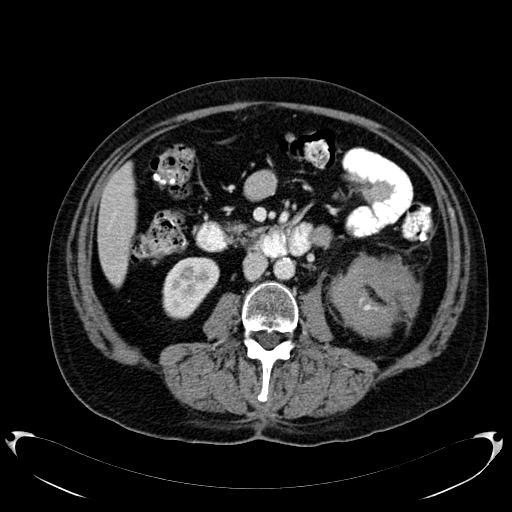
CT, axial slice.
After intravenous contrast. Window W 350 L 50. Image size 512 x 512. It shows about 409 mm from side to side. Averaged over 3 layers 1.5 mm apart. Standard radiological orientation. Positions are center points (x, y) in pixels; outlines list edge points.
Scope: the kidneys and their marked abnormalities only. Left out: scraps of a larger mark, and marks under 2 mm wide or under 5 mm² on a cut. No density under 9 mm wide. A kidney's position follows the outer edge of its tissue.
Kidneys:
Right kidney tissue: outline (187, 258) (205, 258) (213, 260) (218, 265) (220, 275) (218, 282) (209, 291) (194, 312) (187, 318) (177, 319) (170, 317) (166, 313) (164, 308) (163, 289) (166, 275) (180, 260); the slice crosses its lower pole. No left kidney tissue is outlined on this cut, only the abnormality.
| Finding | Site and notes | Size | Density | Location |
|---|---|---|---|---|
| abnormality, left kidney | - | 71 x 64 mm | mean about 50 HU | outline (360, 256) (370, 256) (377, 260) (383, 261) (389, 260) (392, 258) (399, 260) (419, 284) (420, 295) (416, 310) (410, 314) (400, 312) (394, 318) (390, 326) (389, 332) (383, 336) (371, 337) (359, 333) (346, 322) (335, 307) (331, 297) (332, 288) (347, 271) (352, 263) |
The right kidney shows no marked abnormality here.